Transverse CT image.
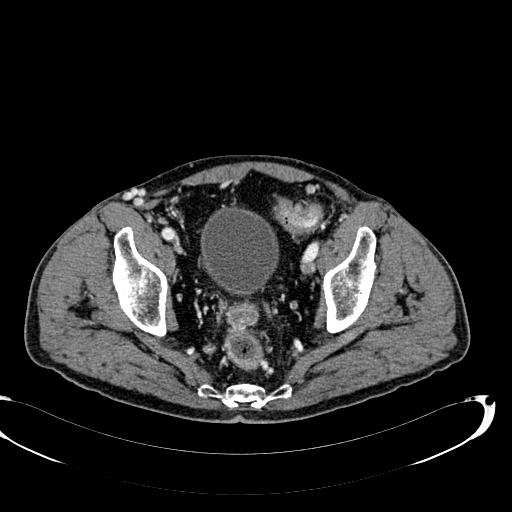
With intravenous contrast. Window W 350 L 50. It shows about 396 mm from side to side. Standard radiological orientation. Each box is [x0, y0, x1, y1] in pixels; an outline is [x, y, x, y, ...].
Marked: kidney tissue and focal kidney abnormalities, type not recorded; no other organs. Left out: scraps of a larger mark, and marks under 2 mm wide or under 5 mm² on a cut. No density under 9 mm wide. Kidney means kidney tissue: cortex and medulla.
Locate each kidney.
No kidney is on this slice, which lies roughly 13 cm below the level of the kidney.
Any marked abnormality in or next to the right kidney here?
No.
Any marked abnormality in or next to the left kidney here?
No.